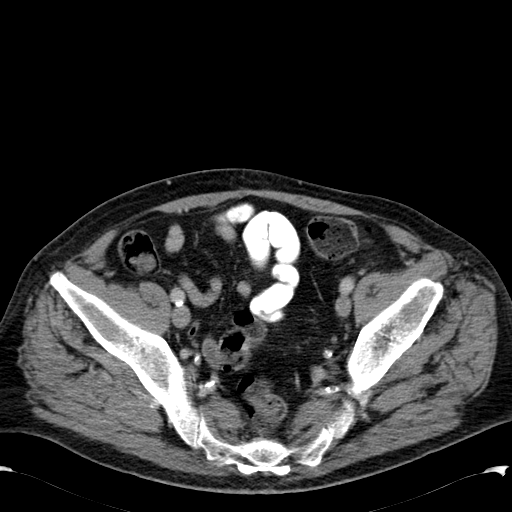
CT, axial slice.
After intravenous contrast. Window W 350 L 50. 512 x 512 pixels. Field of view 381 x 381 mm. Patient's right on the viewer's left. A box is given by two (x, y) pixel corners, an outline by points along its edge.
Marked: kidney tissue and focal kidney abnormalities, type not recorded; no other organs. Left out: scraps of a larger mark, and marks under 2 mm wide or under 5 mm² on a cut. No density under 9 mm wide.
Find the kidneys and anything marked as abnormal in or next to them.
No kidney is on this slice, which lies roughly 12 cm below the level of the kidneys.